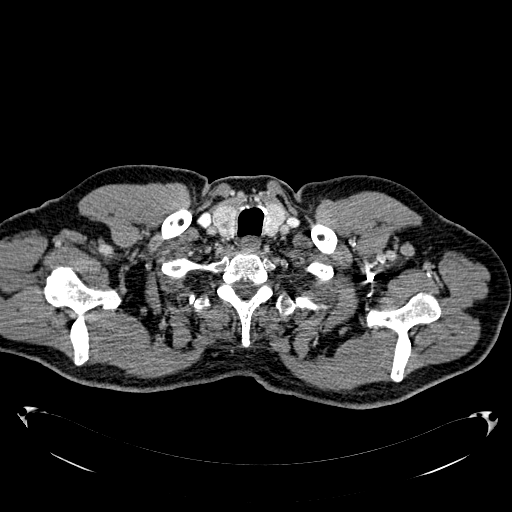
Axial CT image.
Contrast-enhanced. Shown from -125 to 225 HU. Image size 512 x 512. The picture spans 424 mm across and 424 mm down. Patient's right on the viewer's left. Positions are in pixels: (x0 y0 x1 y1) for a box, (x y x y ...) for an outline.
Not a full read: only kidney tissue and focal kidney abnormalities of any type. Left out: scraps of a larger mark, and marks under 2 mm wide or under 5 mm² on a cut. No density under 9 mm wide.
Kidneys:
The slice lies above the level of the kidney, by roughly 27 cm; no kidney tissue is cut.